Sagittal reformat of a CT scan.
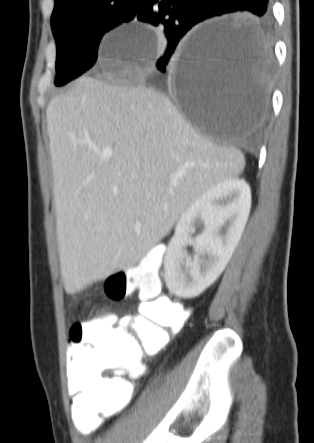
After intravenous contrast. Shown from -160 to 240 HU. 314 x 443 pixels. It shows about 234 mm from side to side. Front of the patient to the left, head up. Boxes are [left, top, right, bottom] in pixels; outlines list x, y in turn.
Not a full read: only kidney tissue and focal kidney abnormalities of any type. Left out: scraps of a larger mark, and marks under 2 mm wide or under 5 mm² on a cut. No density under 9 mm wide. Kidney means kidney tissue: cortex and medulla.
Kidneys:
Right kidney [163, 177, 253, 301].
No abnormality is recorded in the right kidney on this cut.